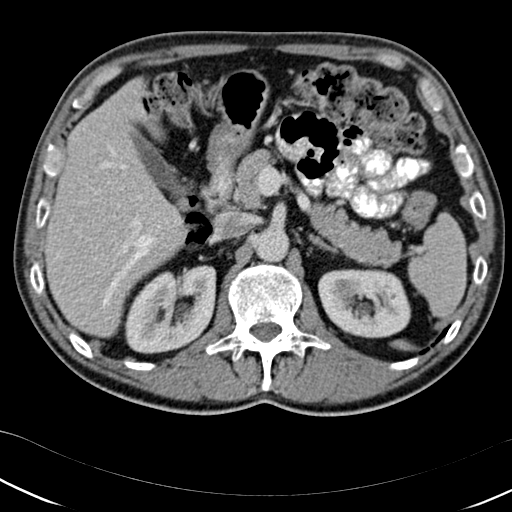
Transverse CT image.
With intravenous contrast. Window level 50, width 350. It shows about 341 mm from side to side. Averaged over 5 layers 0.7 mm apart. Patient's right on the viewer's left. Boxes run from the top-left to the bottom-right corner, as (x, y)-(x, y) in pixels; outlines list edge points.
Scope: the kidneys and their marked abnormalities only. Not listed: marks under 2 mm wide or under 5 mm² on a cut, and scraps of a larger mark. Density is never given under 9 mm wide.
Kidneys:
The right renal parenchyma is at (124, 264)-(218, 356). The left renal parenchyma is at (316, 268)-(412, 340).
The right kidney shows no marked lesion here.